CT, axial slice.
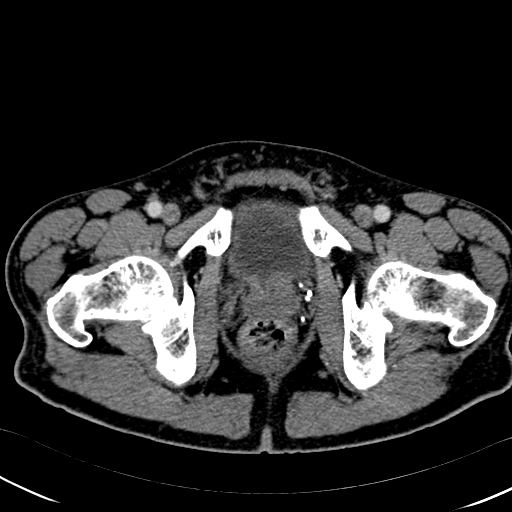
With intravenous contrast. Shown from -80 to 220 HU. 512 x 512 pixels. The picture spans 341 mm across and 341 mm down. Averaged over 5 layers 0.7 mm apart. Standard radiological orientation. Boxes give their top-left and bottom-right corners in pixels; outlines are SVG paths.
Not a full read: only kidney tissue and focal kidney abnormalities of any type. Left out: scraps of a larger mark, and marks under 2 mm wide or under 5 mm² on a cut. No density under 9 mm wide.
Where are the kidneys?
The slice lies below the level of the kidneys, by roughly 20 cm; no kidney tissue is cut.
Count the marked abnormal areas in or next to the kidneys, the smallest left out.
None.